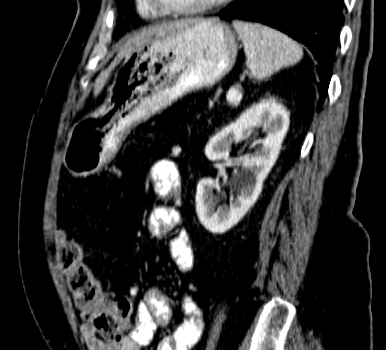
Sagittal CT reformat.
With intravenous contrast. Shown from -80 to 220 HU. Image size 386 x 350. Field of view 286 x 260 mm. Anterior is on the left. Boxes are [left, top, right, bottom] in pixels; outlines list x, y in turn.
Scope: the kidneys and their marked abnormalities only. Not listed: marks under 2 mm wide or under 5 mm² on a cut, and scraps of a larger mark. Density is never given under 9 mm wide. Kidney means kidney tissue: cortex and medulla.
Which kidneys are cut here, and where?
Left kidney tissue: outline [262, 99, 275, 99, 282, 103, 287, 108, 290, 114, 288, 131, 284, 137, 278, 159, 272, 167, 271, 171, 268, 173, 268, 176, 264, 181, 260, 196, 252, 208, 233, 228, 226, 232, 220, 232, 215, 234, 209, 232, 198, 220, 197, 211, 195, 208, 195, 192, 197, 189, 197, 184, 199, 180, 202, 178, 218, 178, 217, 195, 219, 198, 218, 204, 220, 206, 222, 204, 228, 204, 230, 202, 230, 197, 234, 196, 238, 190, 243, 190, 248, 186, 252, 186, 257, 181, 254, 173, 249, 170, 239, 170, 235, 174, 234, 168, 240, 164, 240, 160, 243, 158, 243, 156, 253, 151, 259, 140, 263, 138, 263, 133, 260, 131, 254, 131, 244, 139, 234, 144, 230, 149, 228, 160, 215, 160, 211, 162, 205, 156, 206, 144, 217, 131, 219, 131, 222, 127, 231, 123, 235, 119, 238, 119, 239, 116, 246, 109, 254, 103, 258, 103].
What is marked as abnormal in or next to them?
The left kidney has a lesion of 21 x 15 mm, mid portion, at [228, 169, 258, 192]; attenuation near 10 HU, close to water in density.